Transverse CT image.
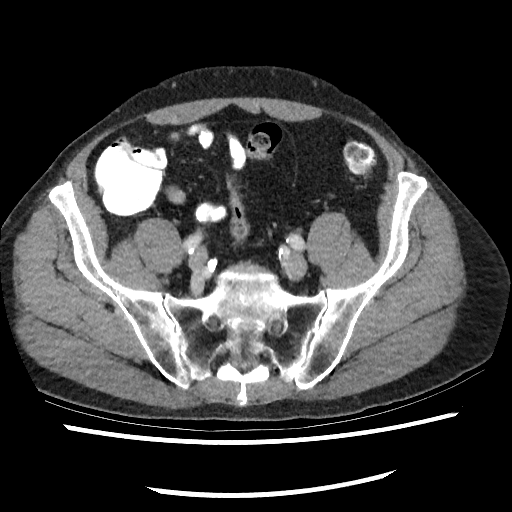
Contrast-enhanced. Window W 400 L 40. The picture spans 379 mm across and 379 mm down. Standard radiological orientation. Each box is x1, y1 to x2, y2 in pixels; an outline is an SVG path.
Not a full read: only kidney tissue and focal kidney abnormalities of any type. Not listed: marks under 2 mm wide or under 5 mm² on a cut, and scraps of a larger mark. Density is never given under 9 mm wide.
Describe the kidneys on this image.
This slice is roughly 10 cm below the level of the kidneys and shows no kidney.